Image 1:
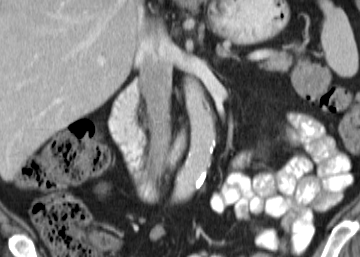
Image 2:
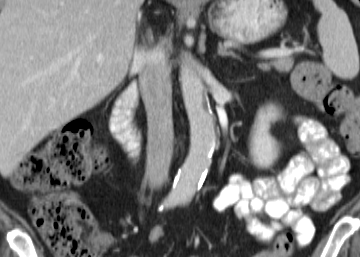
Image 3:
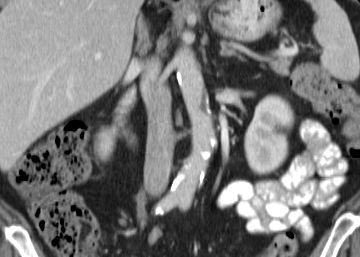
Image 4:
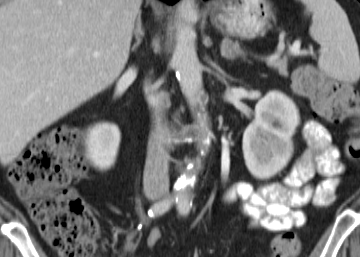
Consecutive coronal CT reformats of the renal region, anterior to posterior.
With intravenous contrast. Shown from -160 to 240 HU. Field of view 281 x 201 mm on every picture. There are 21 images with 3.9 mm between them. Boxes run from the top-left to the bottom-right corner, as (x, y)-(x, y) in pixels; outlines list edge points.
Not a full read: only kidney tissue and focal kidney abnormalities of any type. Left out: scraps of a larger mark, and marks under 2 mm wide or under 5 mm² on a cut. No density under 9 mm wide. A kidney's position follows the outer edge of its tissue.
The left kidney comes into view on image 2. The right kidney comes into view on image 3. On image 3, right kidney (95, 128)-(115, 159) and left kidney (243, 94)-(296, 177). The left kidney shows a lesion that goes on past image 4.
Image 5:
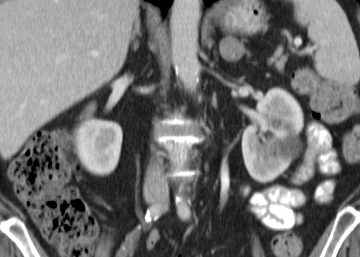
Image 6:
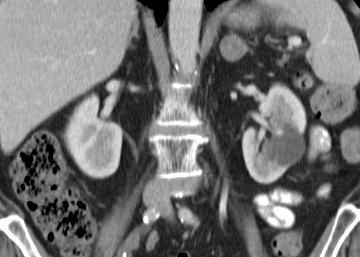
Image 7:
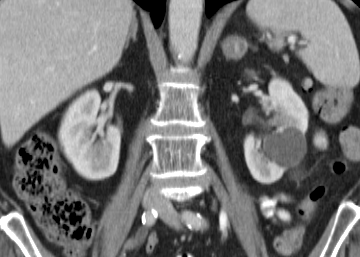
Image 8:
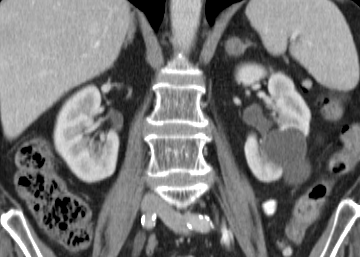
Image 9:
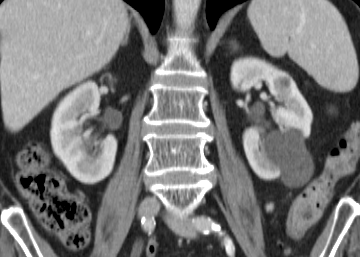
On image 6, right kidney (64, 92)-(125, 181). The left kidney has a lesion of 8 by 7 mm, anterior part, at the junction of the lower pole and interpolar region, on images 4 to 5, widest on image 5 at (270, 118)-(283, 129). Another lesion on the left continues beyond image 9.
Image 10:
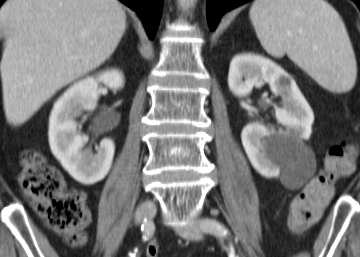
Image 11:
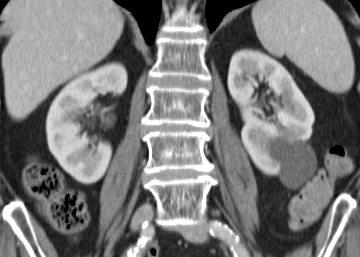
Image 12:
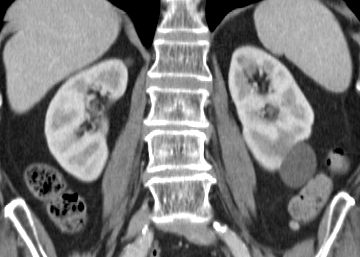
On image 11, right kidney (45, 61)-(129, 186) and left kidney outline (241, 50) (258, 51) (281, 63) (289, 71) (296, 85) (299, 87) (299, 89) (308, 100) (309, 104) (312, 106) (313, 112) (315, 114) (315, 121) (313, 123) (312, 132) (309, 139) (310, 142) (305, 140) (297, 140) (295, 138) (280, 136) (271, 137) (268, 140) (268, 153) (272, 160) (275, 163) (279, 164) (279, 174) (268, 175) (262, 171) (253, 162) (241, 137) (241, 132) (244, 125) (241, 107) (233, 99) (227, 86) (231, 59) (234, 54). The left kidney has a lesion of 11 by 10 mm, anterolateral part, at the junction of the interpolar region and upper pole, on images 9 to 10, widest on image 10 at (277, 74)-(292, 88); about 15 HU inside, close to water in density. Left renal lesion, seen on image 12, (237, 57)-(243, 64); under 5 mm on this cut. A lesion on the right continues beyond image 12. A further lesion on the left goes on past image 12.
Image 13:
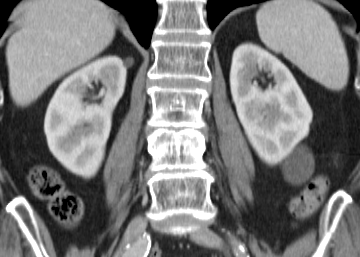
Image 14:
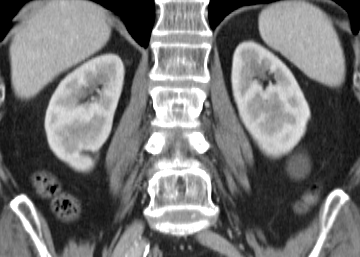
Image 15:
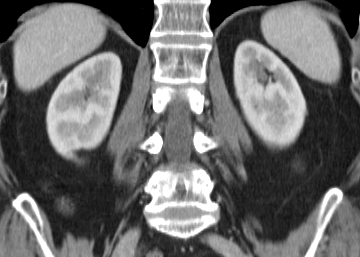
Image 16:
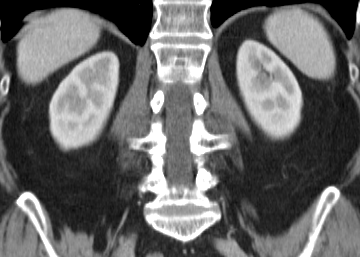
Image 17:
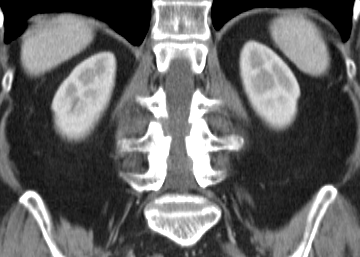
Image 15: right kidney (45, 49)-(123, 159) and left kidney (232, 38)-(308, 148). The right kidney has a lesion of 10 by 9 mm, anteromedial upper pole, on images 12 to 13, widest on image 13 at (121, 56)-(135, 70). The left kidney has a lesion of 49 by 34 mm, lateral lower pole, on images 5 to 14, widest on image 10 at outline (290, 130) (298, 131) (298, 134) (303, 138) (304, 142) (311, 149) (316, 163) (313, 176) (304, 184) (303, 187) (298, 190) (288, 190) (282, 184) (279, 178) (279, 168) (276, 165) (273, 165) (264, 153) (265, 142) (263, 138) (266, 138) (267, 135) (277, 133) (279, 131); attenuation near 10 HU, near water density. Right renal lesion, posterior part, at the junction of the lower pole and interpolar region, seen on image 15, (78, 147)-(90, 152).
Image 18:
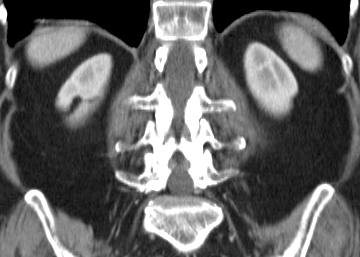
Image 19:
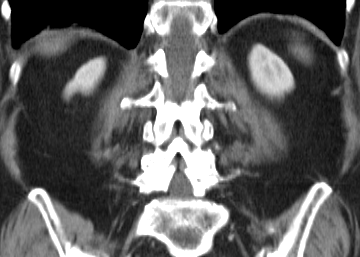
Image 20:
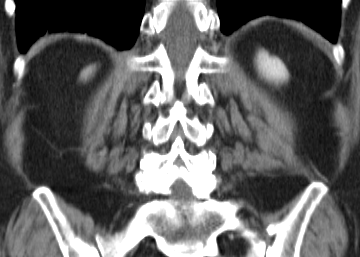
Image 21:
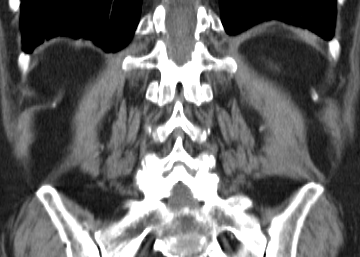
No lesion is marked on images 18 to 21. Right kidney: last seen on image 19. Left kidney: last seen on image 20.
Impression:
Right kidney: about 11 cm long, about 150 mL of kidney tissue, two marked lesions.
Left kidney: about 12 cm long, about 170 mL of kidney tissue, four marked lesions seen on these images.